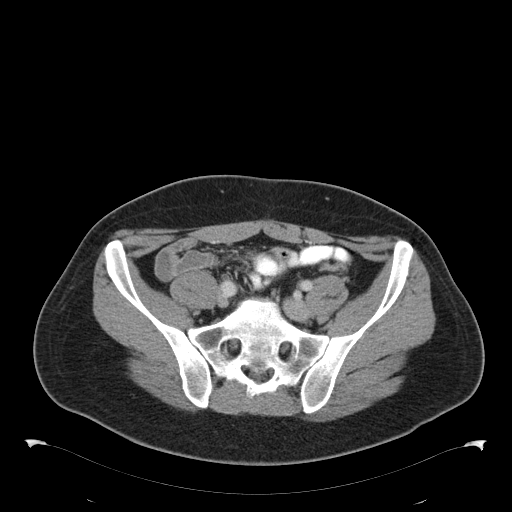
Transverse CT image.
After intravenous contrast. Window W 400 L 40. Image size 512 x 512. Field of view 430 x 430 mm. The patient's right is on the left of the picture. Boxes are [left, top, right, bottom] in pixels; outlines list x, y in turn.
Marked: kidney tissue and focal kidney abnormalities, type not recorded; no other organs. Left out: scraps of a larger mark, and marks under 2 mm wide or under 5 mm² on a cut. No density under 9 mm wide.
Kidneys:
No kidney is on this slice, which lies roughly 10 cm below the level of the kidneys.